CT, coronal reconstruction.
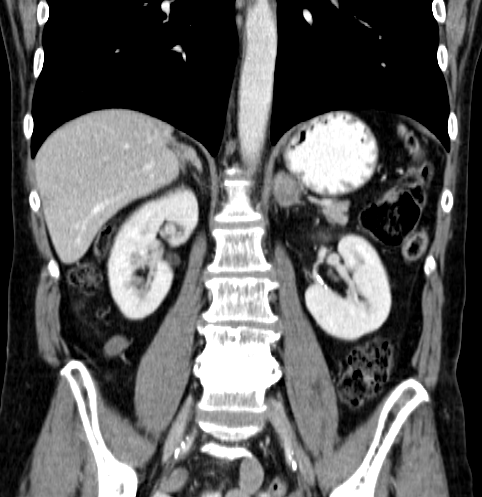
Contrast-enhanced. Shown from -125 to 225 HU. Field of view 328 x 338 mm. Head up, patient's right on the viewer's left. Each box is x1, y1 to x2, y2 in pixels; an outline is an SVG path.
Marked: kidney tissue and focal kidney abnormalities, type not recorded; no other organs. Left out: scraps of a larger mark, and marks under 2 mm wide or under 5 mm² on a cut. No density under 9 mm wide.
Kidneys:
Right kidney tissue: outline M180 188H186L196 198L199 210V220L196 226L191 231L188 232L184 231L179 224L169 221L165 222L155 231L156 241L150 249L151 251L147 257V260L143 263L140 261L137 263L135 276L138 281L148 280L150 277V273L155 271L158 257H161L171 266L173 273L172 282L163 300L155 311L139 320H131L122 312L114 302L111 292V283L108 275V265L113 252L114 239L120 227L143 205L153 200H157L172 190Z. Left kidney tissue: outline M343 235H359L369 241L376 250L382 263V266L390 281L391 305L388 316L379 329L362 336L358 340H341L331 336L322 328L312 312L307 307L305 300V292L307 288L314 284L326 285L332 291L343 298H347L349 296V289L353 288L356 286L353 284V276L345 267V261L337 251L338 243L341 236Z.
No focal abnormality is marked in either kidney on this image.